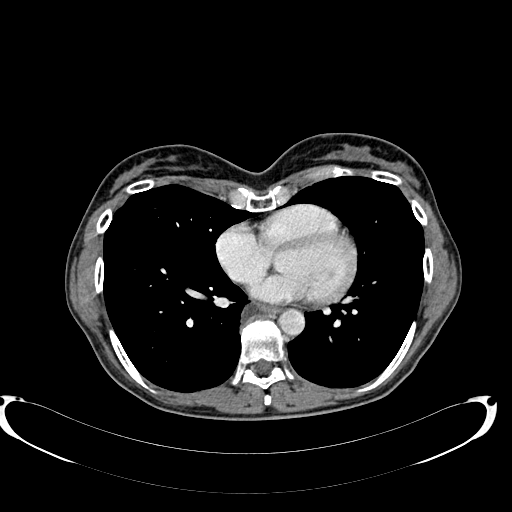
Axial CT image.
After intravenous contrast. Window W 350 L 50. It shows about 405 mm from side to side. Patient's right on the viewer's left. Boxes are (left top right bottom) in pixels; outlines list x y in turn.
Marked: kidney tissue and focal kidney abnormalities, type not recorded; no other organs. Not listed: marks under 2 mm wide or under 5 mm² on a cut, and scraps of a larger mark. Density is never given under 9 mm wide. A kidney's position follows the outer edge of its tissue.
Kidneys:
This slice is about 10 cm above the level of the kidney and shows no kidney.